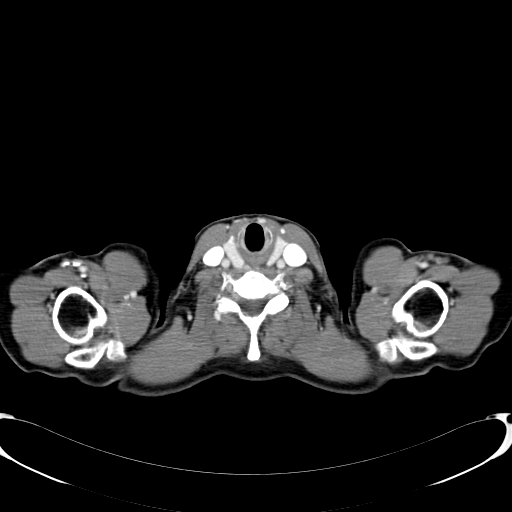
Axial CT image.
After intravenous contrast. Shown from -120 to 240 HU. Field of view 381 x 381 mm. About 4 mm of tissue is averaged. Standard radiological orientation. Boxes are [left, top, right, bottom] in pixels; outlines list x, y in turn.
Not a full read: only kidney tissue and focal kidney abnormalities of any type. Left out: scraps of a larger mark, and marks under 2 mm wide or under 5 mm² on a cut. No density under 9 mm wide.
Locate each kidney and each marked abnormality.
This slice is about 30 cm above the level of the kidneys and shows no kidney.